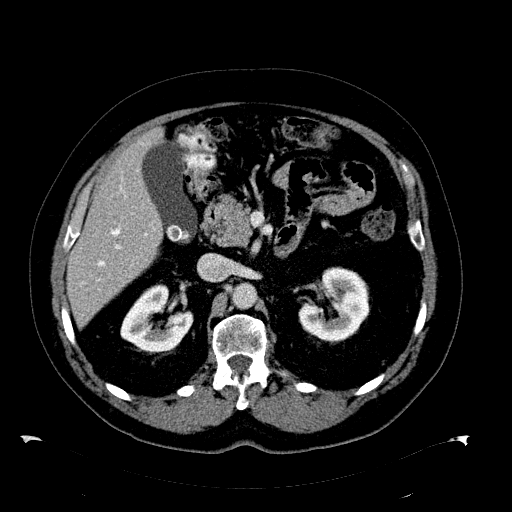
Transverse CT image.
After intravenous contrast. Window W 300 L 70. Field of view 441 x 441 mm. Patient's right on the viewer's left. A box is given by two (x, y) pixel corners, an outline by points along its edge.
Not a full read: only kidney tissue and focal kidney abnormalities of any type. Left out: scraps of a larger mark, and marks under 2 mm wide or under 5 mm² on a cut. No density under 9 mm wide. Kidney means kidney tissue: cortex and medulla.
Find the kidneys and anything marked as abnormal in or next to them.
Right kidney (119, 284)-(195, 354), cut through its interpolar region. Left kidney tissue: (298, 265)-(371, 343), cut through its interpolar region.
No focal abnormality is marked in either kidney on this image.